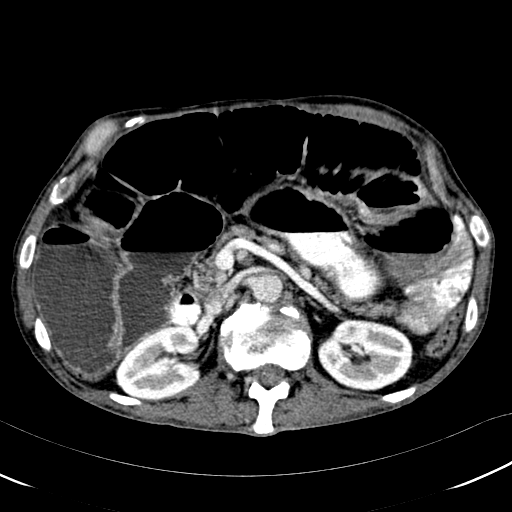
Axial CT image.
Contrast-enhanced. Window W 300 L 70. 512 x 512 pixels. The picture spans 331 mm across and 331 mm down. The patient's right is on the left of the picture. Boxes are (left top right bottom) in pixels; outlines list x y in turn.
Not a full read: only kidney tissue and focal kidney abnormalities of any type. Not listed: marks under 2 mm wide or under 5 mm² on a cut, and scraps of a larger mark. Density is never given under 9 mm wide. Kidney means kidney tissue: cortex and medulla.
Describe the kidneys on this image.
Right kidney tissue: (116 326 202 400); the slice crosses its interpolar region. Left kidney tissue: (318 319 414 392), cut through its interpolar region.
No lesion is recorded in either kidney on this cut.